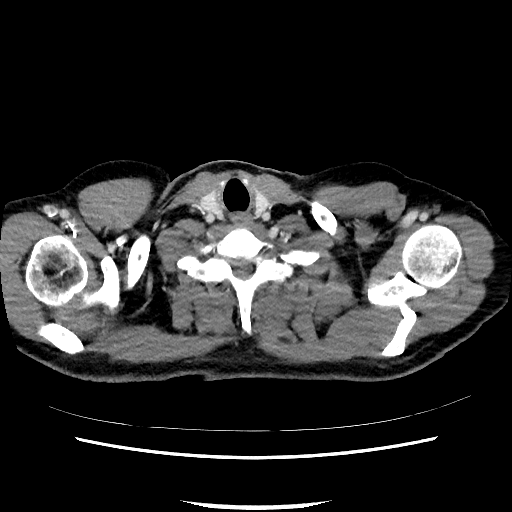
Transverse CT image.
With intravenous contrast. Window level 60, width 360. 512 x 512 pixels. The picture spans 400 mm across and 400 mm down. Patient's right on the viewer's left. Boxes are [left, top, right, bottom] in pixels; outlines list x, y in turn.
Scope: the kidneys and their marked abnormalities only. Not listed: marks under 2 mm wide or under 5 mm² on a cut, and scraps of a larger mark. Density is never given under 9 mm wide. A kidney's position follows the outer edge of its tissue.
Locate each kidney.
The slice lies above the level of the kidneys, by about 27 cm; no kidney tissue is cut.
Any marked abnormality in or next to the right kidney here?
No.
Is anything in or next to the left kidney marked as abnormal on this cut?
No.